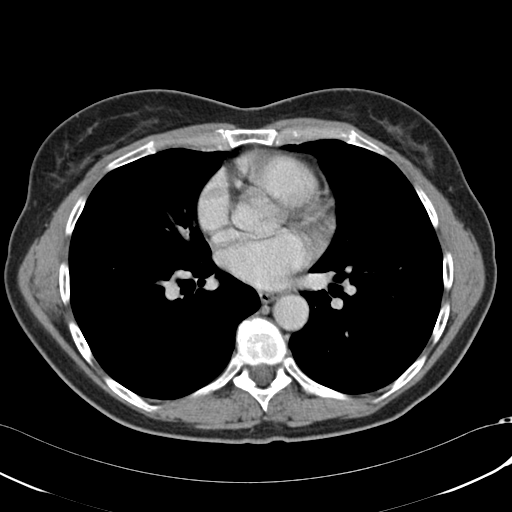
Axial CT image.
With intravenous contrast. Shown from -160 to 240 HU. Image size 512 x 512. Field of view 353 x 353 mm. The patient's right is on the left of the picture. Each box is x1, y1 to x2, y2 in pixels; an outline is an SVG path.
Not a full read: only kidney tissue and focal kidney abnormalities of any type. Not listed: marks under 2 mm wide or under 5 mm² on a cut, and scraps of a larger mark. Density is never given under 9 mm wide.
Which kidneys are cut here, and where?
This slice is about 11 cm above the level of the kidneys and shows no kidney.
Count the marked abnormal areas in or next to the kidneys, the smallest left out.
None.